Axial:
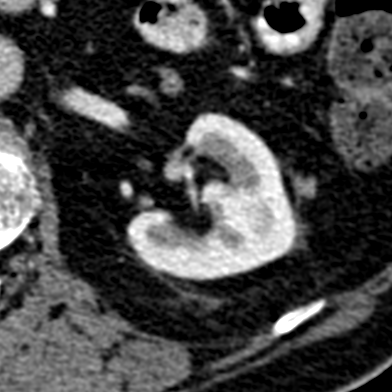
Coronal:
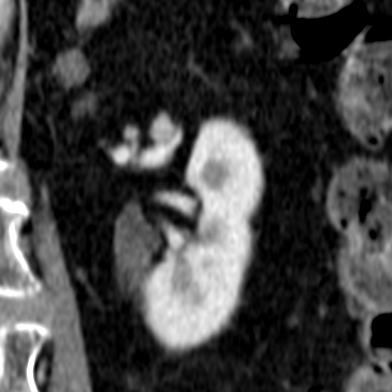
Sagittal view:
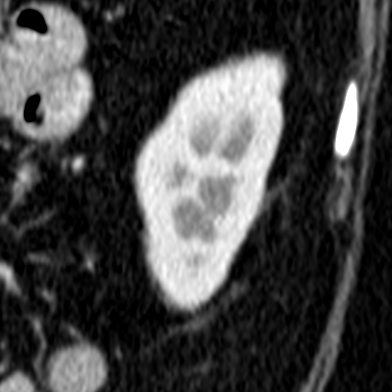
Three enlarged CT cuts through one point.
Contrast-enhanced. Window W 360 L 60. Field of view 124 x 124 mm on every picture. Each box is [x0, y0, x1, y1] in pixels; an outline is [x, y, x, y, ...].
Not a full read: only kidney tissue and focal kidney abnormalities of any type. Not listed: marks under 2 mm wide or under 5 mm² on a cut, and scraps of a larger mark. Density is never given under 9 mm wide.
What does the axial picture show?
Left kidney tissue: [123, 111, 299, 284], at the level of its interpolar region.
No focal abnormality is marked in the left kidney on this image.
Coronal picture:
Left kidney [136, 115, 267, 352].
The left kidney shows no marked lesion here.
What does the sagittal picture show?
Left kidney tissue: [131, 50, 288, 314].
No focal abnormality is marked in the left kidney on this image.